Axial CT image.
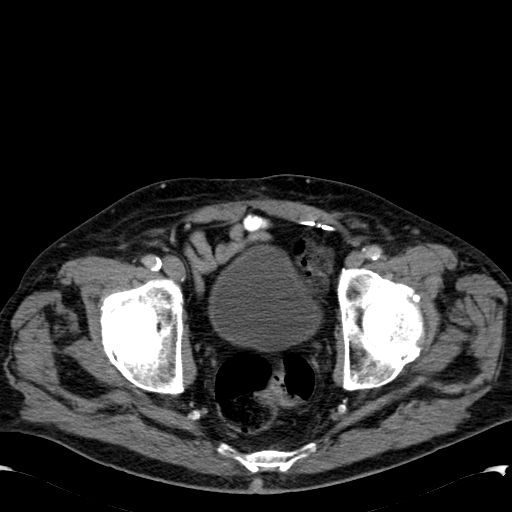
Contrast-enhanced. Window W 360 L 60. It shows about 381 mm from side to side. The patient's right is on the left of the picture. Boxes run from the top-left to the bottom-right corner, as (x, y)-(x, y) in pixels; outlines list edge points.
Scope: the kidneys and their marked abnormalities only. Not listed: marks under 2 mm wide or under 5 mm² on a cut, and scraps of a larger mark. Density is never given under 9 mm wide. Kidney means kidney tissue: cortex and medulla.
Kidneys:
No kidney is on this slice, which lies roughly 16 cm below the level of the kidneys.